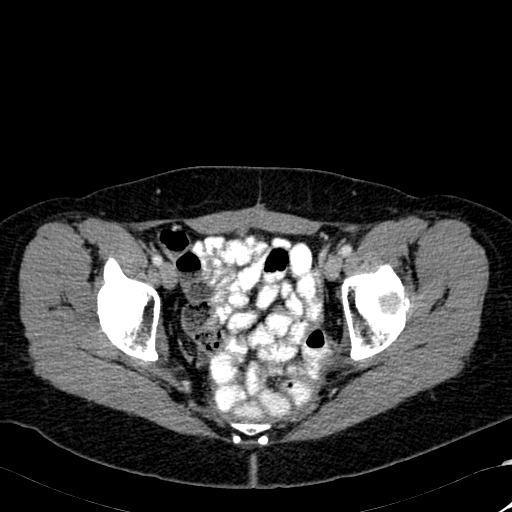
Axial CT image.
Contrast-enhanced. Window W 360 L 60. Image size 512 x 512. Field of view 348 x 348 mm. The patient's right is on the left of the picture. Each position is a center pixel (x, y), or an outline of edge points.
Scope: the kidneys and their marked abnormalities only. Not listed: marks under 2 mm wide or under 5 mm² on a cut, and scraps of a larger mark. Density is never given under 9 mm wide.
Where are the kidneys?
No kidney is on this slice, which lies about 11 cm below the level of the kidneys.
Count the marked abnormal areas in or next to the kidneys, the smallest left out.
None.